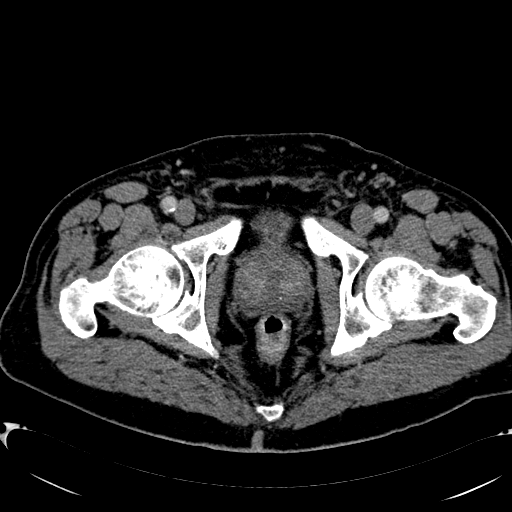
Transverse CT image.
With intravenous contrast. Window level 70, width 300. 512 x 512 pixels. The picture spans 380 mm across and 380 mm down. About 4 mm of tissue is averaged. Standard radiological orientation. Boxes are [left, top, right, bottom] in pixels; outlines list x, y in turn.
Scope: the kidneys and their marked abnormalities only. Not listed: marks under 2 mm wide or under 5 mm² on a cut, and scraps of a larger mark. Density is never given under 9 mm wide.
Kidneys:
This slice is roughly 19 cm below the level of the kidney and shows no kidney.